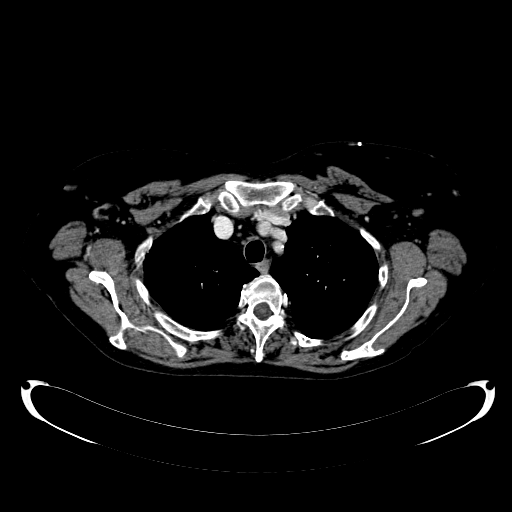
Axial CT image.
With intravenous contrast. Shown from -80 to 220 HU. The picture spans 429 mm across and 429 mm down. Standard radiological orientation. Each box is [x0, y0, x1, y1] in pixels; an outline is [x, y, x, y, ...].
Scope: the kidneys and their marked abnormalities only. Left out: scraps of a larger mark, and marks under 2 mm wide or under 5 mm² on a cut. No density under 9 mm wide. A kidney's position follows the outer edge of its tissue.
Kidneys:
This slice is roughly 20 cm above the level of the kidney and shows no kidney.